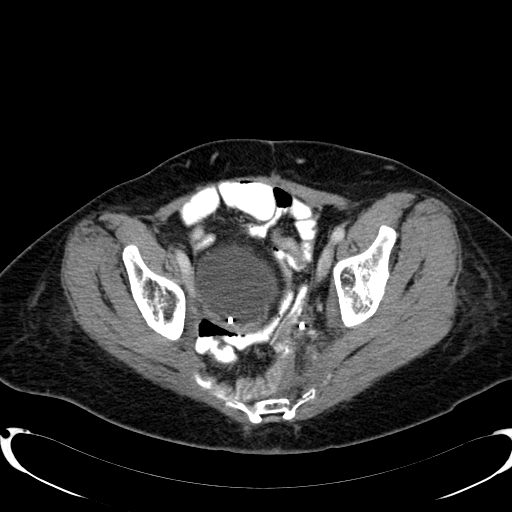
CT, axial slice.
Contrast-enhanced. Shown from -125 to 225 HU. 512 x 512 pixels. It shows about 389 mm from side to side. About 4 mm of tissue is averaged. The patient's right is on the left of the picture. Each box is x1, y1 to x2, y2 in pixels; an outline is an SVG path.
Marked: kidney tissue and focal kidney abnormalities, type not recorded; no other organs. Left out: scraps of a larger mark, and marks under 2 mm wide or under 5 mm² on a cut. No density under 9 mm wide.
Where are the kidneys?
No kidney is on this slice, which lies about 14 cm below the level of the kidneys.
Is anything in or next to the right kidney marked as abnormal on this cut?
No.
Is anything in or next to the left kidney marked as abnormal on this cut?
No.